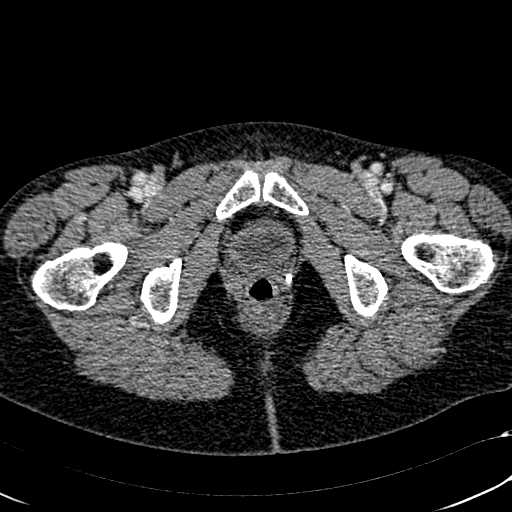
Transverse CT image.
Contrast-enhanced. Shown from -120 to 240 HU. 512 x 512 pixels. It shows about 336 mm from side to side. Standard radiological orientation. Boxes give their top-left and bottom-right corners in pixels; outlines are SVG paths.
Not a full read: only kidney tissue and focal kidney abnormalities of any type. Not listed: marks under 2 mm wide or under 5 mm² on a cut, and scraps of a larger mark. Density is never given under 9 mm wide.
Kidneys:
The slice lies below the level of the kidneys, by about 18 cm; no kidney tissue is cut.